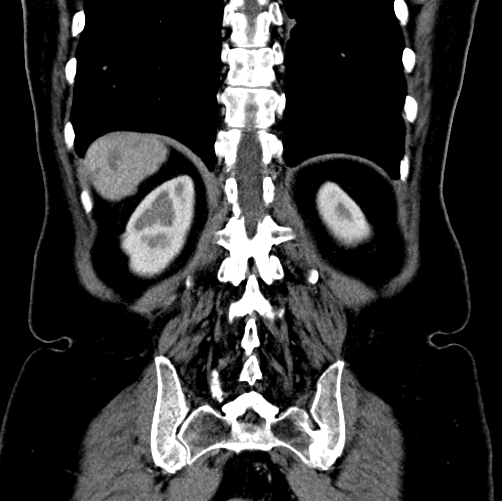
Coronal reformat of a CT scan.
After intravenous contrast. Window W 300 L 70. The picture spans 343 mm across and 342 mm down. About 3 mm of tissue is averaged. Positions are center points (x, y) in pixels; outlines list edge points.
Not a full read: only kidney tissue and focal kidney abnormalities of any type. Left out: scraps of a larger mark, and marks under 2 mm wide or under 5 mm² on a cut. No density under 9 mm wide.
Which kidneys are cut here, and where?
Right kidney tissue: outline (183, 175) (188, 175) (192, 178) (195, 188) (195, 205) (192, 212) (191, 223) (185, 236) (184, 247) (182, 251) (176, 257) (172, 258) (165, 268) (161, 271) (155, 274) (150, 274) (147, 272) (137, 272) (129, 262) (129, 257) (122, 248) (122, 242) (126, 234) (128, 221) (139, 203) (152, 190) (166, 181). Left kidney tissue: outline (327, 182) (333, 182) (342, 188) (360, 207) (363, 216) (371, 227) (372, 235) (368, 240) (343, 240) (341, 237) (335, 236) (328, 230) (323, 215) (316, 204) (319, 195) (319, 190).
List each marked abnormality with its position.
No abnormality is recorded in either kidney on this cut.